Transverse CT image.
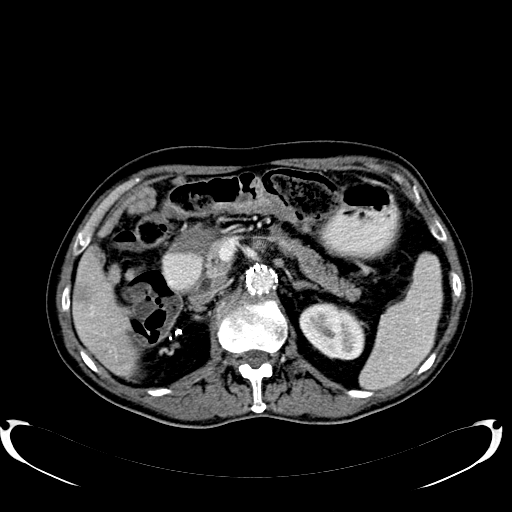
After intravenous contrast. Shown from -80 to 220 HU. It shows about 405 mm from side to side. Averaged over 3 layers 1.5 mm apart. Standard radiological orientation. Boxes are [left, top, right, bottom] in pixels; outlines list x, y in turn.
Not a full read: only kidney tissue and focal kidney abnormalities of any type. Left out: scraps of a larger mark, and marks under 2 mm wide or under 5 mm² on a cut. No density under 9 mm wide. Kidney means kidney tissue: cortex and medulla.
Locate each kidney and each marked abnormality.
The right kidney is not seen on this cut. Left kidney tissue: [298, 301, 366, 362], at the level of its upper pole.
No focal lesion is recorded in the left kidney on this cut.